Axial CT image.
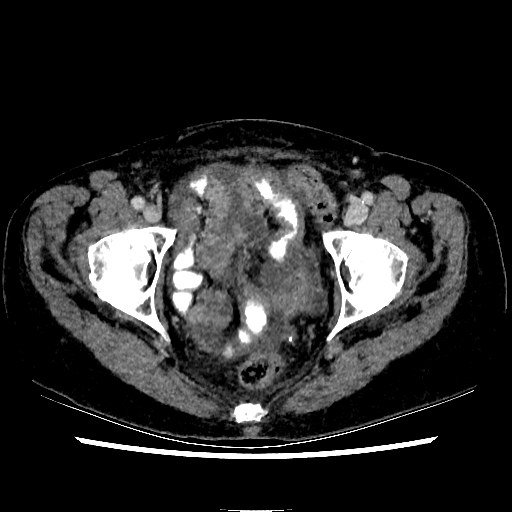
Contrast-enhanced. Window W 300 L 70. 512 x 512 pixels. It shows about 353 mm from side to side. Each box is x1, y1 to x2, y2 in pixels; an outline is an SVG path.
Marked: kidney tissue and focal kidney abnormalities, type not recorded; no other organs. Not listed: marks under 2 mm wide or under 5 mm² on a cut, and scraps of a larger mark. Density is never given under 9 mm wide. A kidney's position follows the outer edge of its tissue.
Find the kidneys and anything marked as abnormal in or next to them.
No kidney is on this slice, which lies about 15 cm below the level of the kidneys.